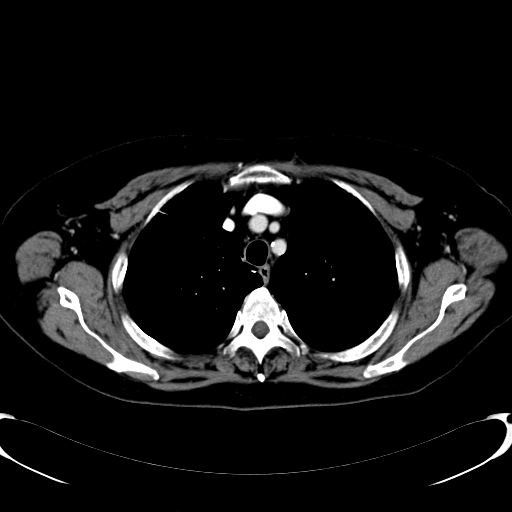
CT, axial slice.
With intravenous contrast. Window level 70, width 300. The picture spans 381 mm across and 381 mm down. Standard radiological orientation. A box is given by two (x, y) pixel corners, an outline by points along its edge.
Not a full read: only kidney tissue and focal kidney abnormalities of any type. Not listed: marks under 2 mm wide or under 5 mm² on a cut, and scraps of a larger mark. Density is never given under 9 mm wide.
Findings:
No kidney is on this slice, which lies about 21 cm above the level of the kidney.